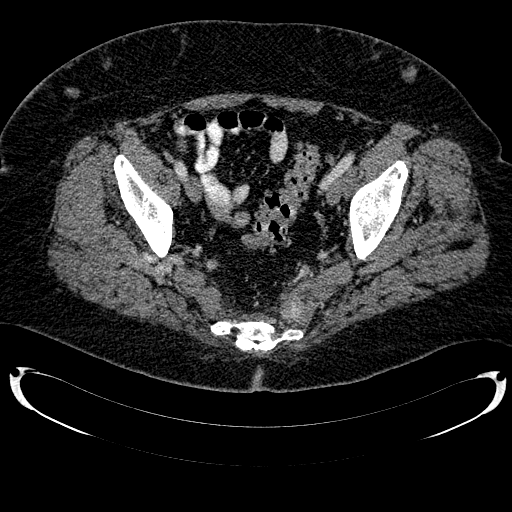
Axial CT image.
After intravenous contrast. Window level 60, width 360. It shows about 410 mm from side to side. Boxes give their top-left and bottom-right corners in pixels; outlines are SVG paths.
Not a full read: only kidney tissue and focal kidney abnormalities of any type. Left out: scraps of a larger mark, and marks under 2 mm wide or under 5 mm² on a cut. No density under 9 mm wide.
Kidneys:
The slice lies below the level of the kidney, by roughly 11 cm; no kidney tissue is cut.